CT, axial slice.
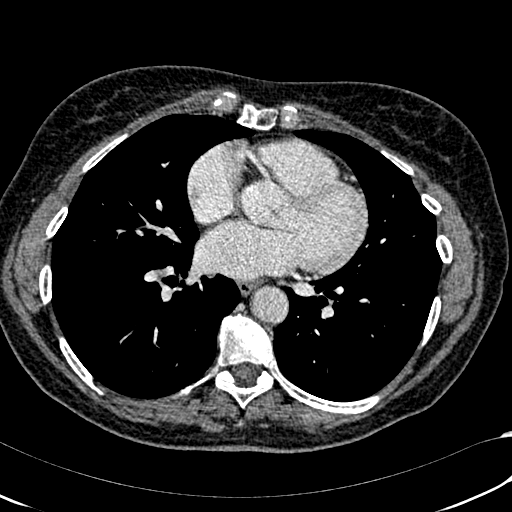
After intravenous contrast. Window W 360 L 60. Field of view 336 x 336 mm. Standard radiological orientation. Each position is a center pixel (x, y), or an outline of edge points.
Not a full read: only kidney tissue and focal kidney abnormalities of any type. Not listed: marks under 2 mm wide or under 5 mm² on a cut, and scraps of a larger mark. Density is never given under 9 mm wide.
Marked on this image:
The slice lies above the level of the kidneys, by about 11 cm; no kidney tissue is cut.